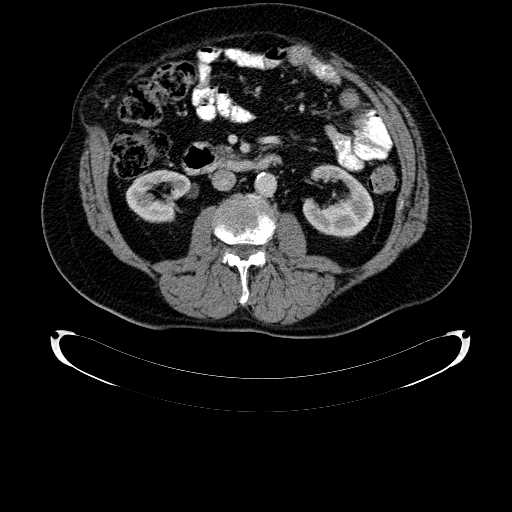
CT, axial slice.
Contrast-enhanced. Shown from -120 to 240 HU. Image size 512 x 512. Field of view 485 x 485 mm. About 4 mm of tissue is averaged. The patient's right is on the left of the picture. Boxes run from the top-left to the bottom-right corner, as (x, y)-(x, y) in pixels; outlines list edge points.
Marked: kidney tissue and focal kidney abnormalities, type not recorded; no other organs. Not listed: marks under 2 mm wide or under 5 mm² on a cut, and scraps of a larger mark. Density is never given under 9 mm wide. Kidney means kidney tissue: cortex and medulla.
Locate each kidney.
Right kidney tissue: outline (163, 170) (170, 170) (186, 176) (190, 181) (191, 188) (183, 195) (174, 199) (174, 221) (167, 223) (151, 223) (143, 219) (131, 209) (127, 201) (127, 191) (139, 176). Left kidney tissue: outline (322, 166) (336, 167) (353, 176) (372, 197) (374, 205) (372, 219) (357, 234) (353, 236) (340, 237) (323, 233) (312, 226) (306, 219) (303, 212) (303, 205) (306, 200) (310, 200) (321, 209) (326, 209) (332, 206) (337, 200) (340, 202) (346, 200) (348, 196) (352, 194) (346, 185) (340, 179) (334, 177) (319, 177) (317, 179) (312, 175) (313, 171), cut through its interpolar region.
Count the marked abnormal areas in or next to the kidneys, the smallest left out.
None to list on this cut.
No focal abnormality is marked in the right kidney on this image.